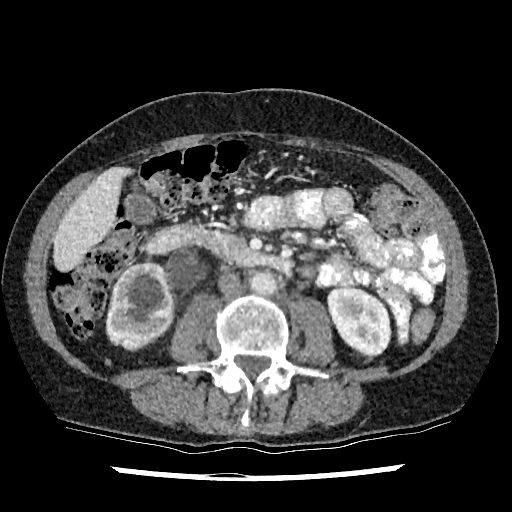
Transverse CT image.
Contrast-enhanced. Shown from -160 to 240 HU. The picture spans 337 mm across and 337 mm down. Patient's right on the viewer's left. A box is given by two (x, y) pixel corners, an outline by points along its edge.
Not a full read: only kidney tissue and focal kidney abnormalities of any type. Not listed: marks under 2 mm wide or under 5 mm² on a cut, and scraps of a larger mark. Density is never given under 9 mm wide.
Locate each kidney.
Right kidney (104, 261)-(175, 353), cut through its lower pole. Left kidney (326, 285)-(394, 359), at the level of its lower pole.
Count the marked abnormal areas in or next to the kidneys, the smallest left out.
None.
No focal abnormality is marked in either kidney on this image.